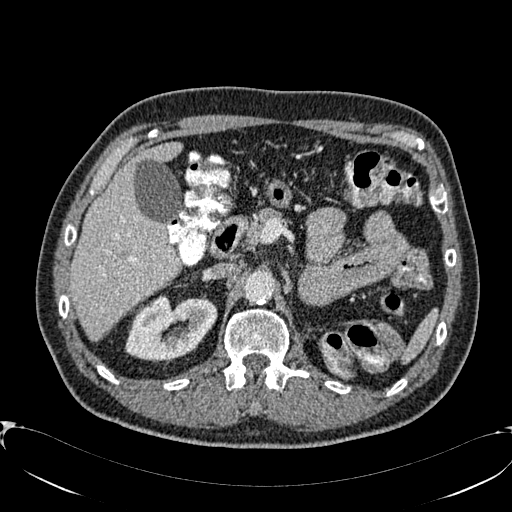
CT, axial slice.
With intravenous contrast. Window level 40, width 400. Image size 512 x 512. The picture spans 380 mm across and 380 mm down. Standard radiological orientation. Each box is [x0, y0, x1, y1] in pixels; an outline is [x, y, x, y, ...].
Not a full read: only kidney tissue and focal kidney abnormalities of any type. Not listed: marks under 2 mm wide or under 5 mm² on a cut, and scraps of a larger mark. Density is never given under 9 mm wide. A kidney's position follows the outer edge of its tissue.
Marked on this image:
Right kidney tissue: [125, 296, 219, 361]. The left kidney is absent.
No focal abnormality is marked in the right kidney on this image.